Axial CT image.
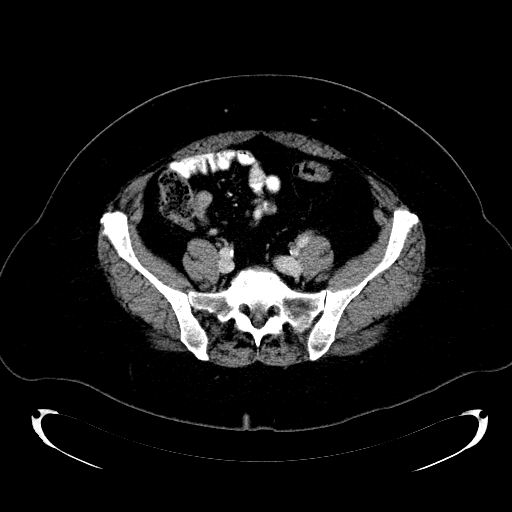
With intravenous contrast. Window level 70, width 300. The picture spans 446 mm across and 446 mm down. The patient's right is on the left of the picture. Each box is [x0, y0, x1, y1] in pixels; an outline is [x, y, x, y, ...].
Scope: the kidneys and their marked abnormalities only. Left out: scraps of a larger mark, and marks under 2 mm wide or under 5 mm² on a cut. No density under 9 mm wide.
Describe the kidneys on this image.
No kidney is on this slice, which lies about 6 cm below the level of the kidneys.